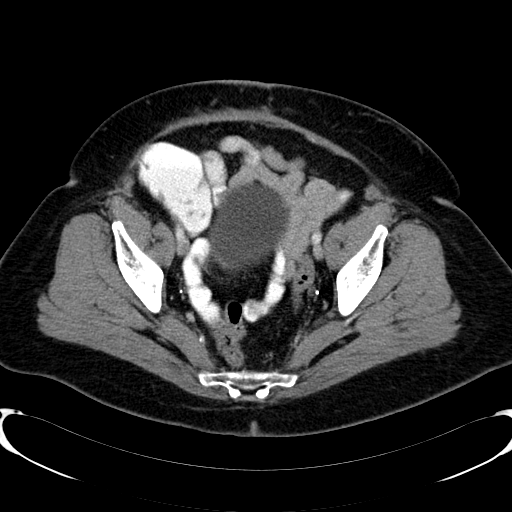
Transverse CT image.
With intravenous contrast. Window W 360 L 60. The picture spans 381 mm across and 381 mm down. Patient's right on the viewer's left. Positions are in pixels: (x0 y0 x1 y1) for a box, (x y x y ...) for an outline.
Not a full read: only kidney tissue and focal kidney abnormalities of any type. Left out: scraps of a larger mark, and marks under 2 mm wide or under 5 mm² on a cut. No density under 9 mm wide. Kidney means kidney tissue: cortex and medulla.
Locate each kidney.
This slice is about 12 cm below the level of the kidneys and shows no kidney.
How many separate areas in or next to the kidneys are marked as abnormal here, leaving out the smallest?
None.